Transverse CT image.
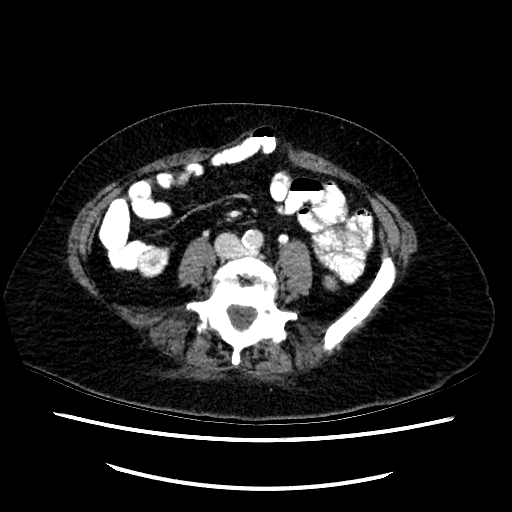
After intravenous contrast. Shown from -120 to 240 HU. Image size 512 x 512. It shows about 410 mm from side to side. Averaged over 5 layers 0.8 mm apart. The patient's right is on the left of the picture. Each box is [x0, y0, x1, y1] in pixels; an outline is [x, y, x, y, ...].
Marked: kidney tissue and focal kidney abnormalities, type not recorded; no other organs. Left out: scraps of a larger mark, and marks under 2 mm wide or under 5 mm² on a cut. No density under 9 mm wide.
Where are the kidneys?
The right renal parenchyma is at [135, 247, 169, 278]; the slice crosses its lower third. Left kidney [322, 274, 337, 291].
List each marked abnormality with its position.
No focal abnormality is marked in either kidney on this image.